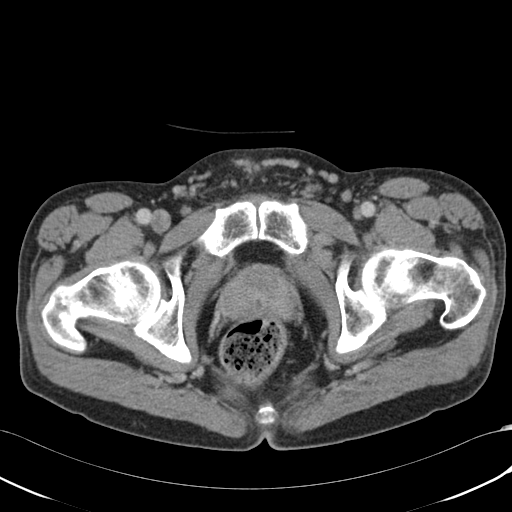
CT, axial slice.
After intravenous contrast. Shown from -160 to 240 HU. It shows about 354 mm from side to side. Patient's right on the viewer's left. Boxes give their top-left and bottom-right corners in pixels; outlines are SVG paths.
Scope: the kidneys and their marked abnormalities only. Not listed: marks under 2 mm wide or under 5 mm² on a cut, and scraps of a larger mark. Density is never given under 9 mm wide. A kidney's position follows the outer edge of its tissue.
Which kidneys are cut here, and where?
This slice is roughly 18 cm below the level of the kidneys and shows no kidney.
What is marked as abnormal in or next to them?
None.